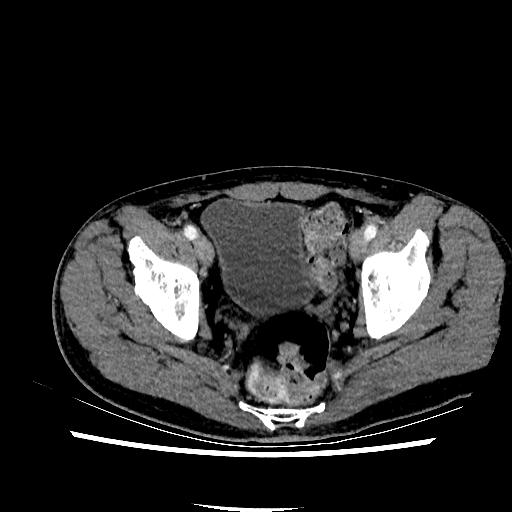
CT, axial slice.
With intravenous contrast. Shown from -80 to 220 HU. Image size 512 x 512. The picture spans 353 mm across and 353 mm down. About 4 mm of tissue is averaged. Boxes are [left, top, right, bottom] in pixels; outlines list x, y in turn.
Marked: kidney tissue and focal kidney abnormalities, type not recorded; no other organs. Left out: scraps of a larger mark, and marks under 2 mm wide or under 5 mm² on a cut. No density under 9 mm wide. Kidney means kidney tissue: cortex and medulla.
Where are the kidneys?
The slice lies below the level of the kidneys, by roughly 15 cm; no kidney tissue is cut.
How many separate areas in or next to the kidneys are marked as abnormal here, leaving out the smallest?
None.